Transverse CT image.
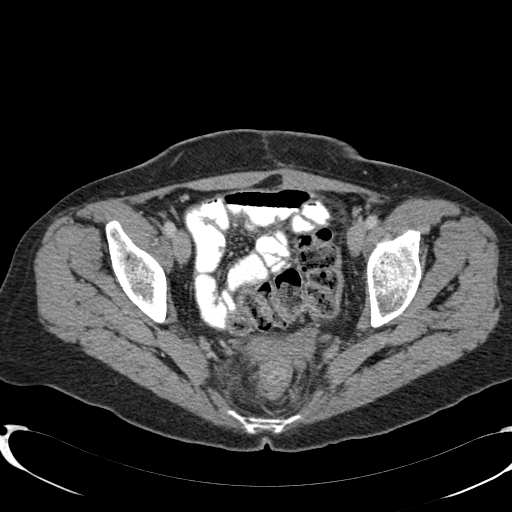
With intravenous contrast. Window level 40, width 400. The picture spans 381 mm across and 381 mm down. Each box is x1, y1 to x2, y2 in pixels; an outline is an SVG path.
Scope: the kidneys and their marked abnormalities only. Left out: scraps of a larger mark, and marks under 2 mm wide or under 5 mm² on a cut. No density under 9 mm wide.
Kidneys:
The slice lies below the level of the kidneys, by about 12 cm; no kidney tissue is cut.